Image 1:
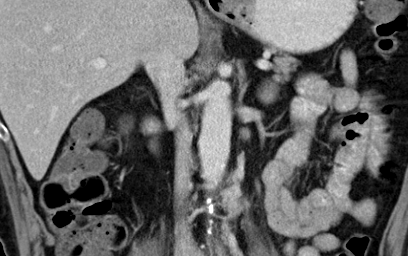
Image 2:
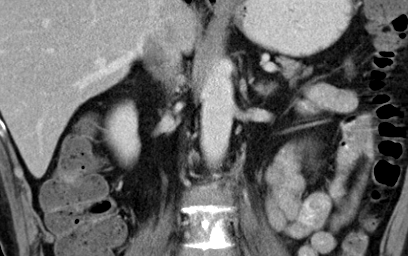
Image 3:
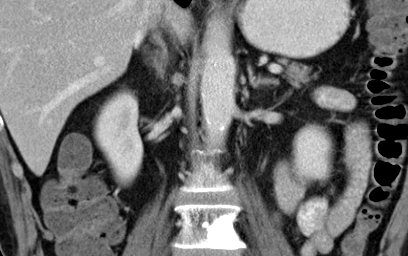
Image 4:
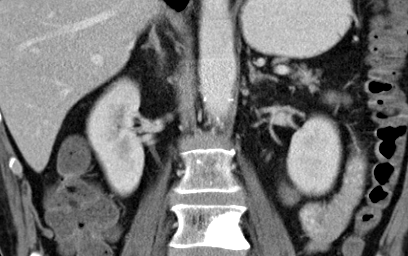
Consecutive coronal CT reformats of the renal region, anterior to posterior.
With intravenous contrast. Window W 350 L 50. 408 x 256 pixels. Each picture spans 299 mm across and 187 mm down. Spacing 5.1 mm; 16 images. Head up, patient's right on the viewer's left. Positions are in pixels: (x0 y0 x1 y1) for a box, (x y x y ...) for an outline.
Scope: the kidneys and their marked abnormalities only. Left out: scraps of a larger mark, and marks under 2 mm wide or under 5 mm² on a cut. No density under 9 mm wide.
Right kidney: first seen on image 2. Left kidney: first seen on image 3. On image 2, right kidney (106 101 142 162). No focal abnormality is marked on images 1 to 4.
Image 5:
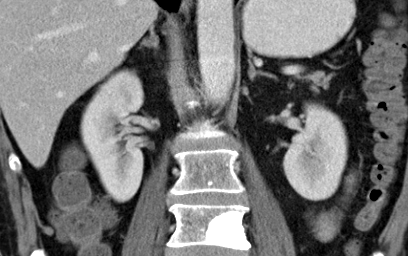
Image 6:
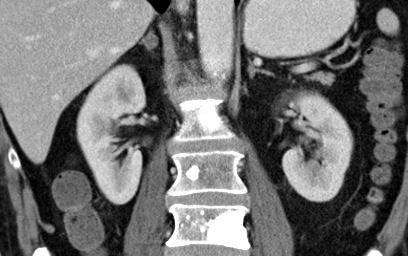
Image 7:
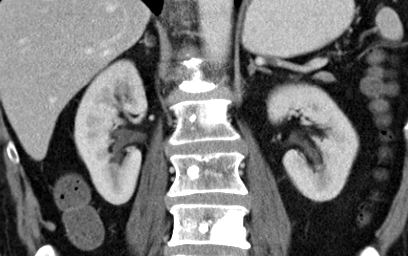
On image 5, right kidney (79 69 146 204) and left kidney (281 102 350 203). No focal abnormality is marked on images 5 to 7.
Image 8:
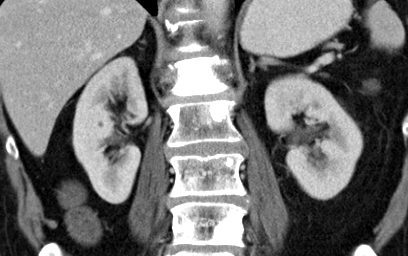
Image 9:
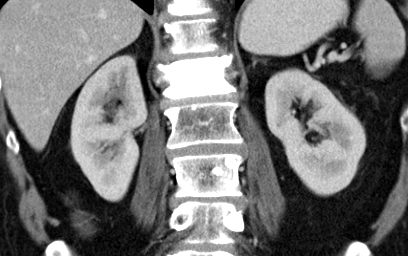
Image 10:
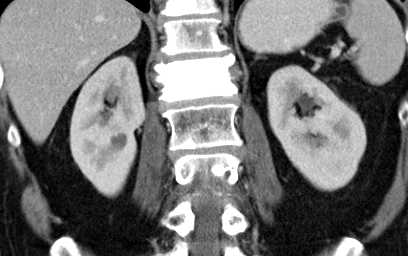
On image 9, right kidney (69 54 149 204) and left kidney (263 68 368 198). A focal abnormality on the right continues beyond image 10.
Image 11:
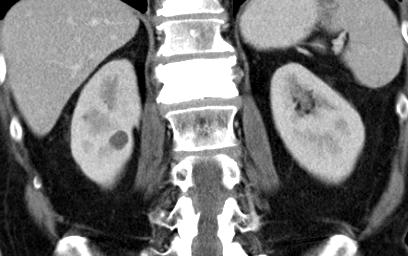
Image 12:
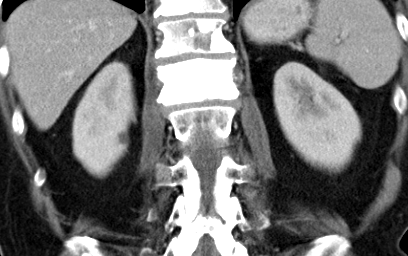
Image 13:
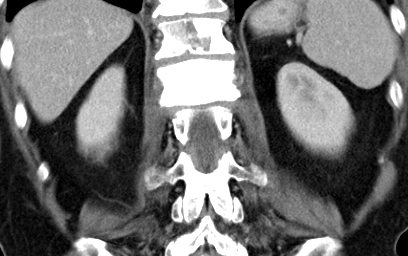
On image 13, right kidney (75 65 127 158) and left kidney (275 60 353 156). The right kidney has a focal abnormality of 8 x 5 mm, posterolateral part, at the junction of the middle third and upper third, seen on image 11, (81 113 89 121). The right kidney has a focal abnormality of 15 x 14 mm, posteromedial middle third, on images 9 to 12, widest on image 11 at (108 129 129 151); average density 15 HU, near water density.
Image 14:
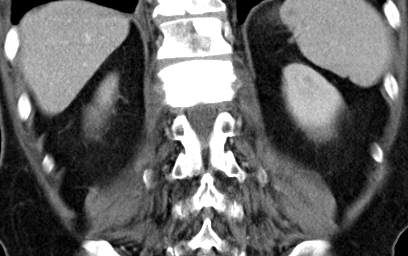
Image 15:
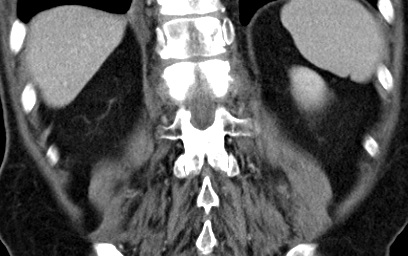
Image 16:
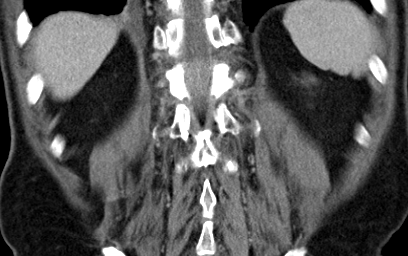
On image 14, right kidney (89 75 118 123) and left kidney (281 62 345 133). No focal abnormality is marked on images 14 to 16. The right kidney ends on image 14. Left kidney: last seen on image 15.
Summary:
Right kidney: about 11 cm long, about 170 mL of kidney tissue, two marked focal abnormalities.
Left kidney: about 11 cm long, about 180 mL of kidney tissue, no marked focal abnormalities.